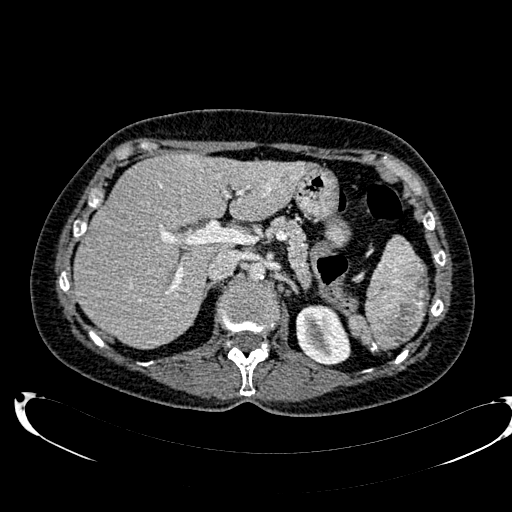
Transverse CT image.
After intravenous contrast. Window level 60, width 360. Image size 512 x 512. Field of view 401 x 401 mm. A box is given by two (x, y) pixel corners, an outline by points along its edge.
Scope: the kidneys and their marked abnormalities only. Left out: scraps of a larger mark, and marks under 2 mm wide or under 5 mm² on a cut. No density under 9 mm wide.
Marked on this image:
No right kidney on this image. Left kidney (294, 306)-(351, 367), at the level of its upper third.
No focal abnormality is marked in the left kidney on this image.